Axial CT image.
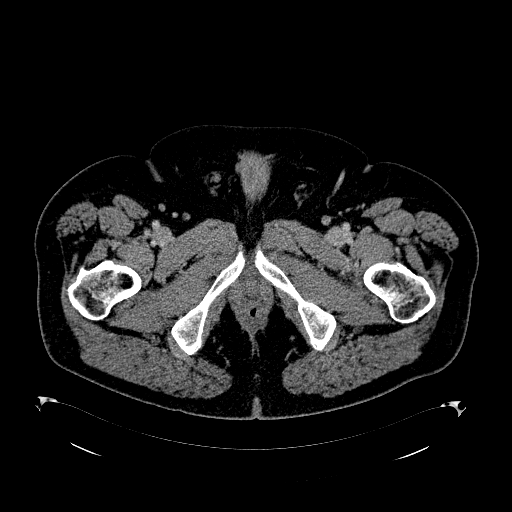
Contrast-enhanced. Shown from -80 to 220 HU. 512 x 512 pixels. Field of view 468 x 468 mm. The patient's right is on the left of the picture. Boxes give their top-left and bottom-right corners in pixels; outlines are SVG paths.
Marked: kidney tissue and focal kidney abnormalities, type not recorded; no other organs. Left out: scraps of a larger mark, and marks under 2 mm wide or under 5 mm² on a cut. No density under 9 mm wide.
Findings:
This slice is roughly 26 cm below the level of the kidneys and shows no kidney.